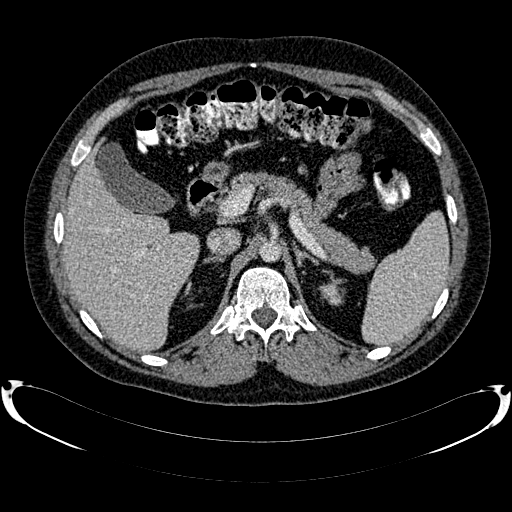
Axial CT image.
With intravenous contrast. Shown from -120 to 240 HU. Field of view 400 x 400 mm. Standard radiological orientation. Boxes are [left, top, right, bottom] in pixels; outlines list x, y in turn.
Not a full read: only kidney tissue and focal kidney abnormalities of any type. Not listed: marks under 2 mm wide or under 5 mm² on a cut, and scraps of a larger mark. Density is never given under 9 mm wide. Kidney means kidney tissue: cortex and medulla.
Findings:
This cut lies at the very end of the right kidney. Left kidney tissue: [318, 278, 344, 307]; the slice crosses its upper pole.
No focal abnormality is marked in the left kidney on this image.